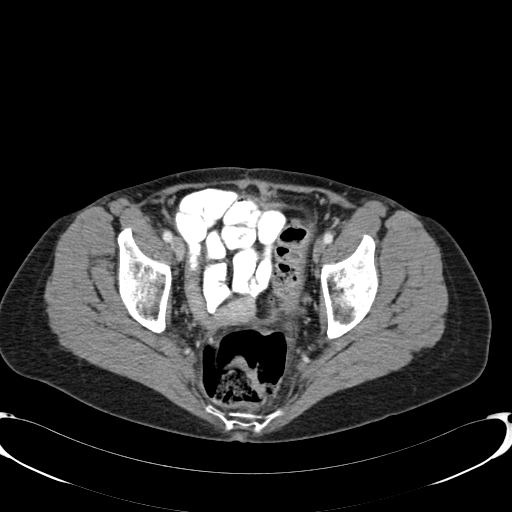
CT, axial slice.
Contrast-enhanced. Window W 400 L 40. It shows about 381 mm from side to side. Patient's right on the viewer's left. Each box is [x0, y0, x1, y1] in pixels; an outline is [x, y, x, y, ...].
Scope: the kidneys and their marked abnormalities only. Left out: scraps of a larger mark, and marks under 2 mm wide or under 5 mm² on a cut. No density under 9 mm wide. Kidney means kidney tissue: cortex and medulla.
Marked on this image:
This slice is roughly 15 cm below the level of the kidneys and shows no kidney.